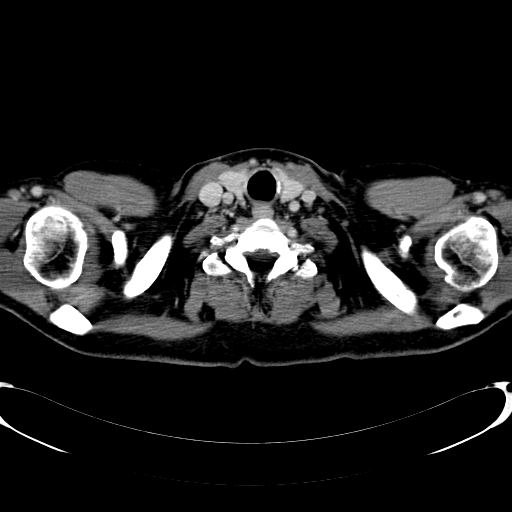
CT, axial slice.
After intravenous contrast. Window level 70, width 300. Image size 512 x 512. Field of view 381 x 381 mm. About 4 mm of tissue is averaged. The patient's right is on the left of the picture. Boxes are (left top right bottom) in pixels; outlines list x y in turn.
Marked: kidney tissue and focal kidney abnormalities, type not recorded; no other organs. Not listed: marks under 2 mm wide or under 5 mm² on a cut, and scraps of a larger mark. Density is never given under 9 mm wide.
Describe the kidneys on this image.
This slice is roughly 25 cm above the level of the kidneys and shows no kidney.